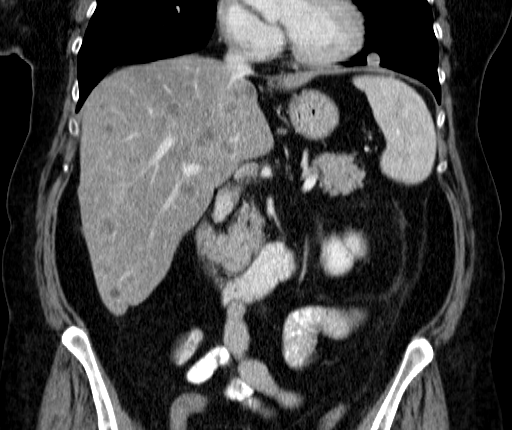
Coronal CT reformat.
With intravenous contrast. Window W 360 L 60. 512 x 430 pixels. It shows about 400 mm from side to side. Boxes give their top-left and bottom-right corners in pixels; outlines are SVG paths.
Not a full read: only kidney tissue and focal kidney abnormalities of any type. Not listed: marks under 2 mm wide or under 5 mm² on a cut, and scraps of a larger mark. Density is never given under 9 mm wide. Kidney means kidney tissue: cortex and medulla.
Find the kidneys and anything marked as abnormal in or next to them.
No right kidney on this image. Left kidney tissue: x1=322 y1=234 x2=365 y2=277.
No focal abnormality is marked in the left kidney on this image.